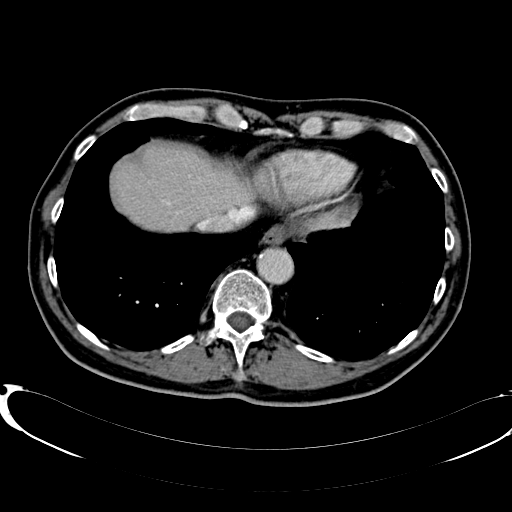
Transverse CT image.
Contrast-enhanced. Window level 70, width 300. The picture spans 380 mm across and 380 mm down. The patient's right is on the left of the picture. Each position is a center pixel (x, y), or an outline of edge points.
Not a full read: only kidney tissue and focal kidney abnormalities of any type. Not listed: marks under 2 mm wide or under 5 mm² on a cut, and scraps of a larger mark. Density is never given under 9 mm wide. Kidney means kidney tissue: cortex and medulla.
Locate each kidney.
This slice is about 9 cm above the level of the kidney and shows no kidney.
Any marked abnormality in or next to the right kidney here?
No.
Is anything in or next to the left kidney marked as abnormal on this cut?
No.